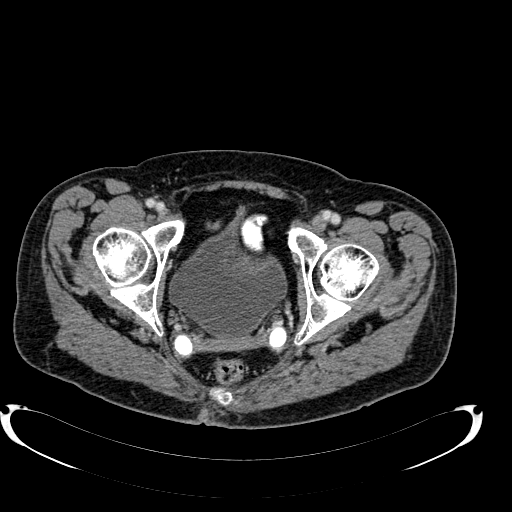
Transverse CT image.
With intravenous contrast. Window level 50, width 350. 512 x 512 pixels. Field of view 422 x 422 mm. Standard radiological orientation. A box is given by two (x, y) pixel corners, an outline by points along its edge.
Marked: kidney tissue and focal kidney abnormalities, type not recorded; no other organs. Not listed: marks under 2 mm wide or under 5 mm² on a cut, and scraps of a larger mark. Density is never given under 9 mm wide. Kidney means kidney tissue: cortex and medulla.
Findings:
This slice is about 18 cm below the level of the kidneys and shows no kidney.